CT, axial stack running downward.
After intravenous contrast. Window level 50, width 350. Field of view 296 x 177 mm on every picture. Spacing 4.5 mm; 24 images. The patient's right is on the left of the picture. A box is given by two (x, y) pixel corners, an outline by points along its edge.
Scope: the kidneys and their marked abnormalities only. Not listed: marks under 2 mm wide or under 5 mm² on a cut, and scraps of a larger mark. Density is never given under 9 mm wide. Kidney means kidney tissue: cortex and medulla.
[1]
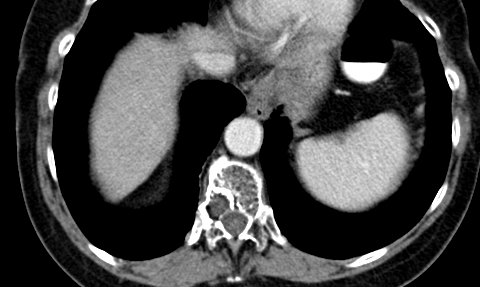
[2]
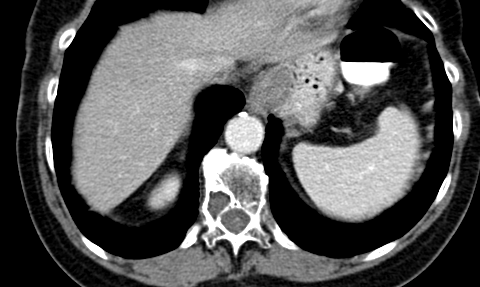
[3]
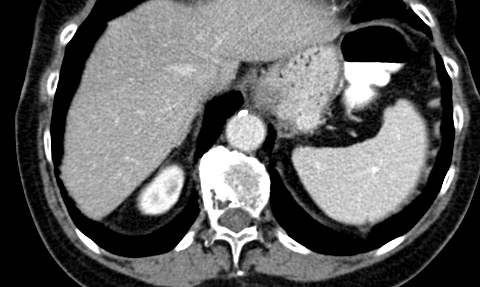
Right kidney: first seen on image 2. Images 1 to 3: no lesion recorded.
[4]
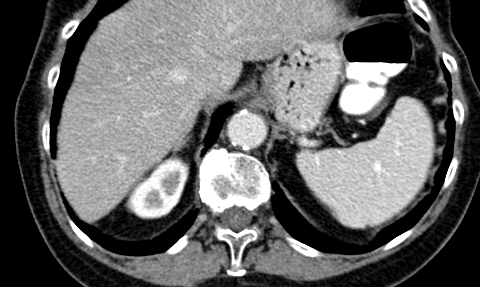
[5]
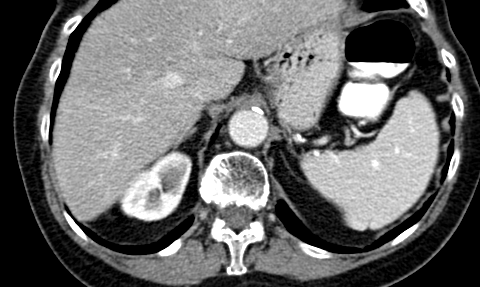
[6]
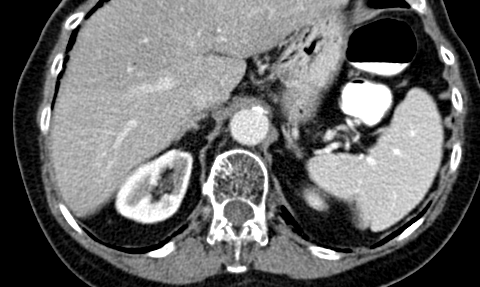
The left kidney comes into view on image 6. Image 5: right kidney (120, 152)-(193, 222). No lesion is marked on images 4 to 6.
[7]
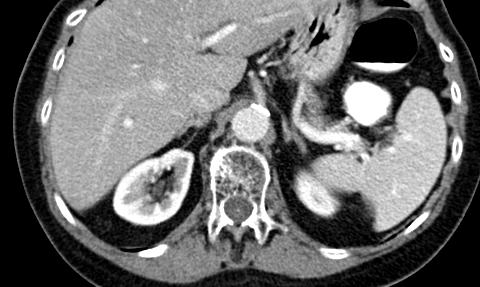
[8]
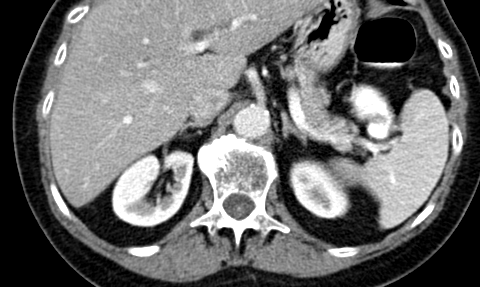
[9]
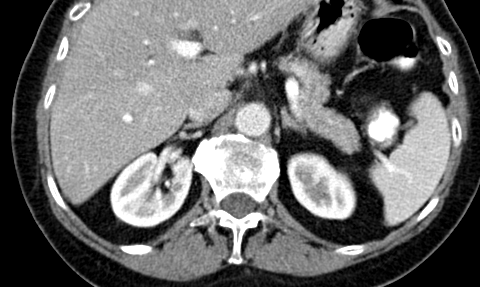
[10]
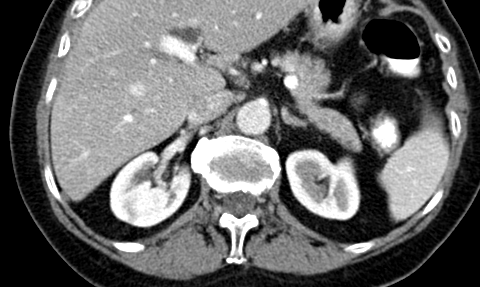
Image 7: right kidney (112, 147)-(195, 227) and left kidney (295, 171)-(338, 218). The right kidney shows a lesion that goes on past image 10.
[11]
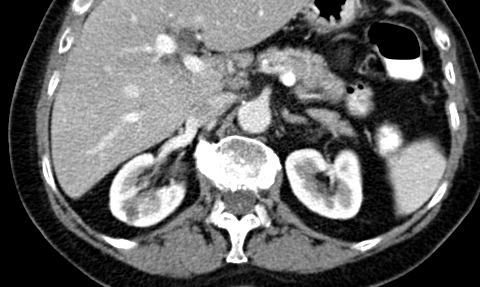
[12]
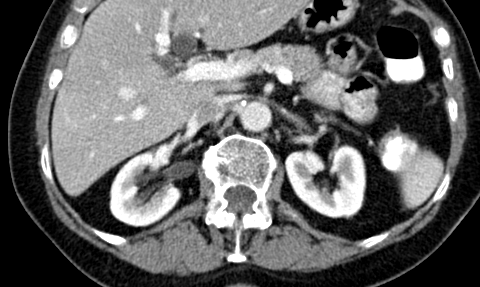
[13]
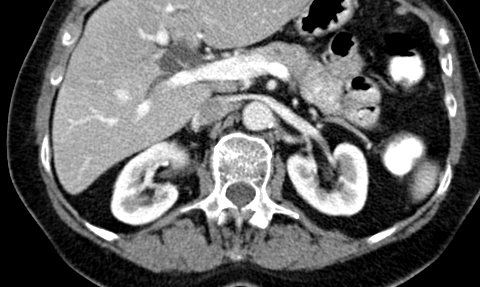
On image 12, right kidney (108, 152)-(181, 228) and left kidney (284, 144)-(367, 219). Lesion of the right kidney, posterolateral mid portion, 10 x 7 mm, seen from image 10 to 11; on image 11 it is at (125, 206)-(139, 223).
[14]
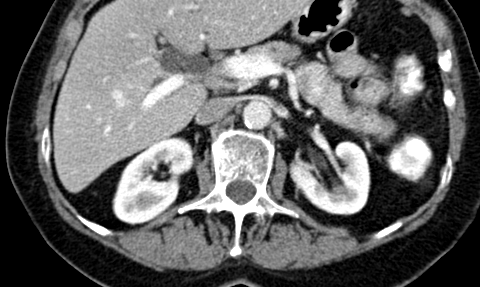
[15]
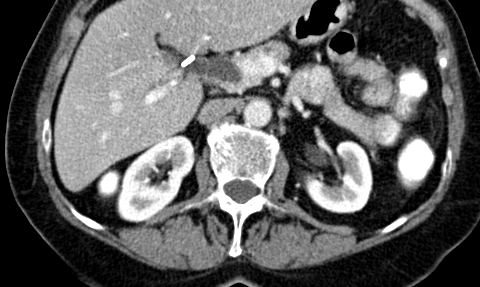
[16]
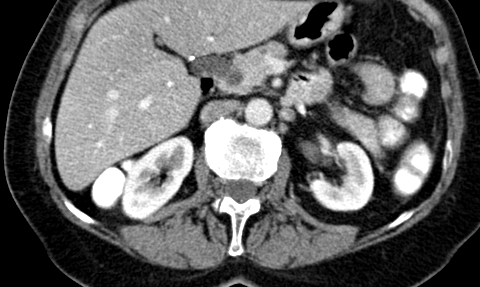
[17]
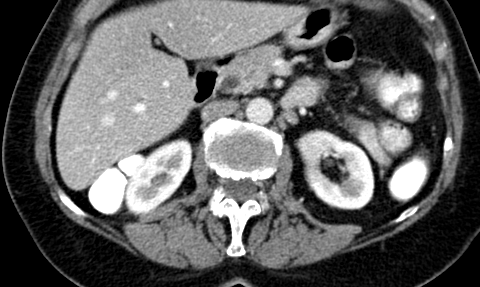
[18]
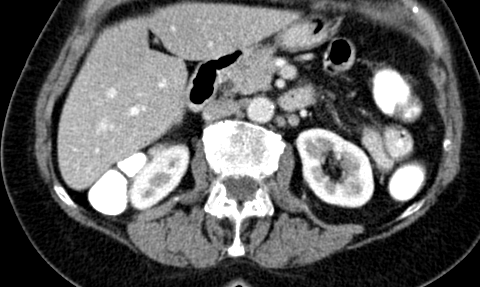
Image 18: right kidney (127, 142)-(191, 211) and left kidney (294, 126)-(376, 209). Images 14 to 18: no lesion recorded.
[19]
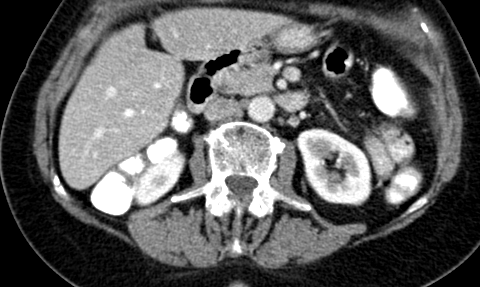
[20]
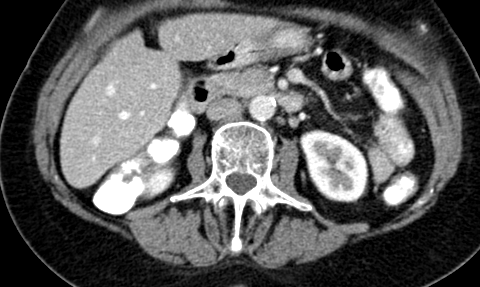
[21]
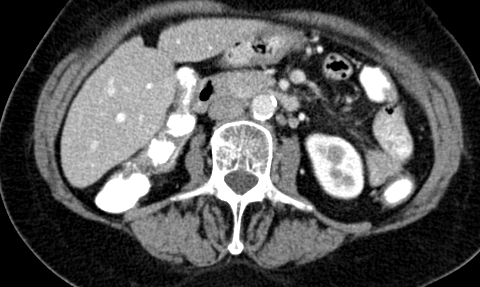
Image 19: right kidney (133, 150)-(186, 206) and left kidney (295, 126)-(372, 206). Images 19 to 21: no lesion recorded. The right kidney ends on image 20.
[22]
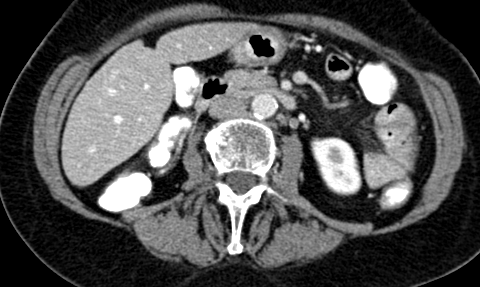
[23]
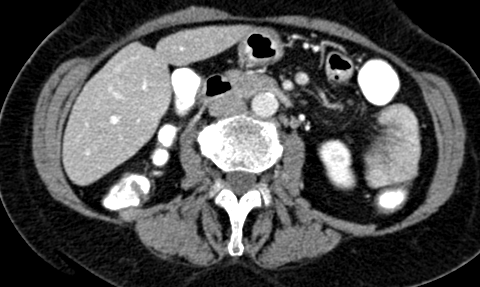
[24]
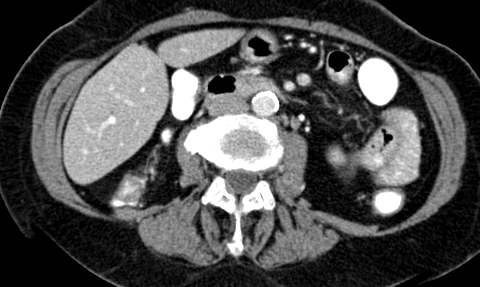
Image 22: left kidney (310, 136)-(363, 196). No lesion is marked on images 22 to 24. The left kidney ends on image 24.
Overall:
The right kidney measures about 8.5 cm from pole to pole (tissue volume about 90 mL), with one marked lesion.
The left kidney measures about 9 cm from pole to pole (tissue volume about 90 mL), with no marked lesions.